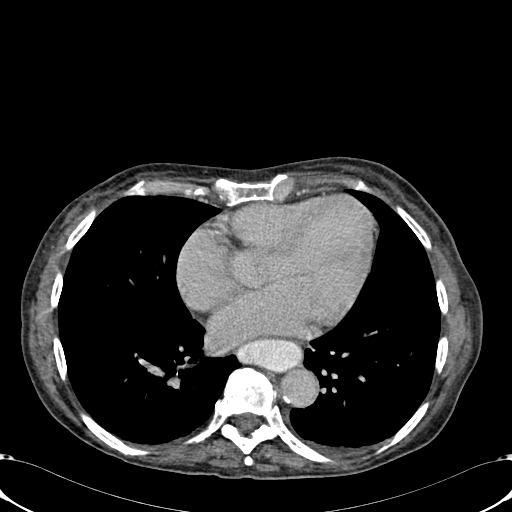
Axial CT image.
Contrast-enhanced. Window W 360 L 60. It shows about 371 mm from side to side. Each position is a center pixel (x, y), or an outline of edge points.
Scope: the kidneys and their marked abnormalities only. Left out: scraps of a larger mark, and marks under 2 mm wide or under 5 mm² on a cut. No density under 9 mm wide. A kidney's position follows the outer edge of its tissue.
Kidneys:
No kidney is on this slice, which lies about 13 cm above the level of the kidneys.